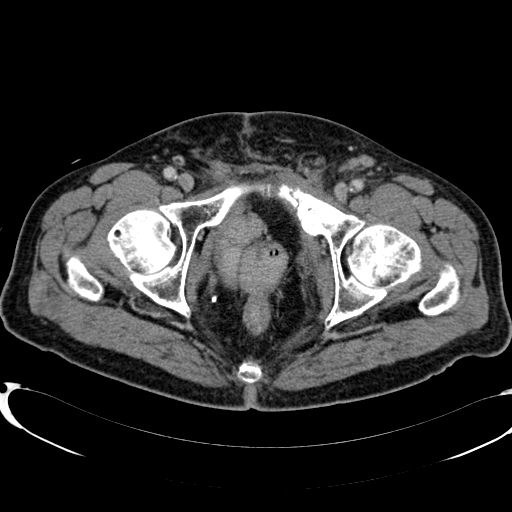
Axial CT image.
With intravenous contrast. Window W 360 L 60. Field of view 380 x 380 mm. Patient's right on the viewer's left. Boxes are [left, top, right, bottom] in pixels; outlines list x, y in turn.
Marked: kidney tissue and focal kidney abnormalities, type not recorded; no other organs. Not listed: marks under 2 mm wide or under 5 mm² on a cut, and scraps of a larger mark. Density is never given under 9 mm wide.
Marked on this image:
No kidney is on this slice, which lies roughly 15 cm below the level of the kidney.